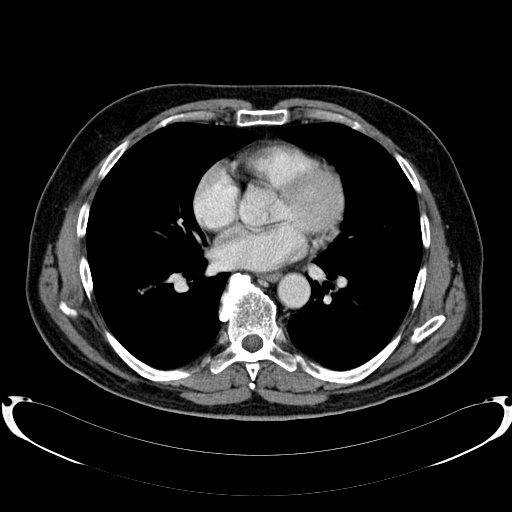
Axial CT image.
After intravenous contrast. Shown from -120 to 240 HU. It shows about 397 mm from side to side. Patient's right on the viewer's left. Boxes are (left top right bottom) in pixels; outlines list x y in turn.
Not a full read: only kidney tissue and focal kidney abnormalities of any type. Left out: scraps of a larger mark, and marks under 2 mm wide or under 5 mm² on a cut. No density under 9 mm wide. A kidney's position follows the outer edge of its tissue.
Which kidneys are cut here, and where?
No kidney is on this slice, which lies roughly 13 cm above the level of the kidneys.
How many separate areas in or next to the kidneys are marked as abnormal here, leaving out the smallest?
None.